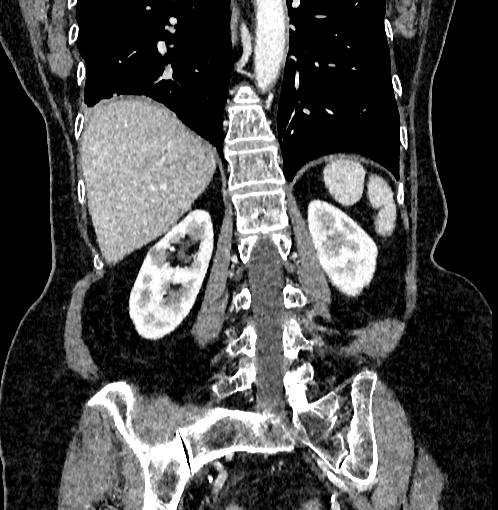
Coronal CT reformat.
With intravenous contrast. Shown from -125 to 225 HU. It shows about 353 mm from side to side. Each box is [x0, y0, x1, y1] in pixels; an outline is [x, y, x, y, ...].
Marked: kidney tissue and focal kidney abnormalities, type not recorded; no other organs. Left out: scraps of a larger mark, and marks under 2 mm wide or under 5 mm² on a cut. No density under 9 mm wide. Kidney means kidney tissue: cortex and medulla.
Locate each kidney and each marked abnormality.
Right kidney [127, 207, 216, 340]. The left renal parenchyma is at [307, 198, 379, 295].
Right renal focal abnormality, at [149, 249, 161, 260]; only its edge is cut here.
No focal abnormality is recorded in the left kidney on this cut.